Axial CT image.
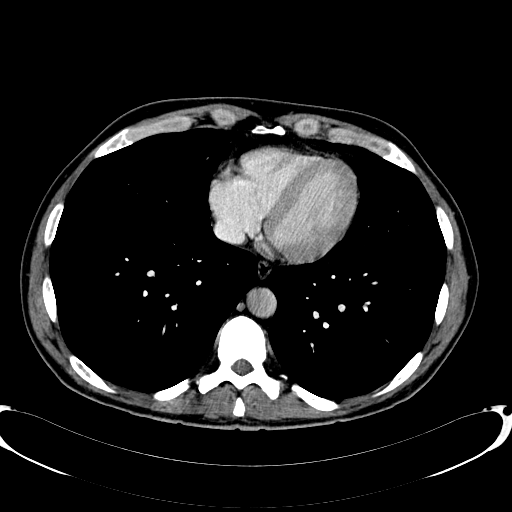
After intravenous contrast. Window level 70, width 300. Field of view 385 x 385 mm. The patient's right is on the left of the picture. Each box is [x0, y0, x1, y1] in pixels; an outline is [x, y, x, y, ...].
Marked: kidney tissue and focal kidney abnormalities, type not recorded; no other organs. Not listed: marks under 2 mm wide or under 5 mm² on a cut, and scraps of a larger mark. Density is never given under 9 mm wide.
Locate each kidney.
The slice lies above the level of the kidneys, by roughly 9 cm; no kidney tissue is cut.
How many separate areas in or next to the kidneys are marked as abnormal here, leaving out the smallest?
None.